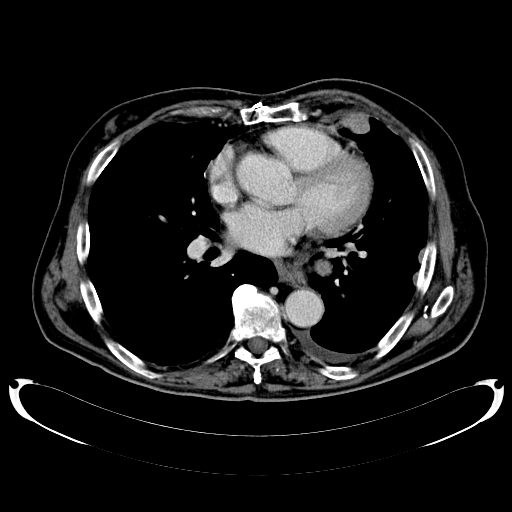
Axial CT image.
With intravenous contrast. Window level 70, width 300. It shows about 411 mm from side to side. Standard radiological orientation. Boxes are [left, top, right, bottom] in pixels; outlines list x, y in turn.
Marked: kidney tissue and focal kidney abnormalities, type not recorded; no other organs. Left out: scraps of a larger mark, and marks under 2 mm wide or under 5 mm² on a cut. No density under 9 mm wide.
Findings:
This slice is roughly 12 cm above the level of the kidneys and shows no kidney.